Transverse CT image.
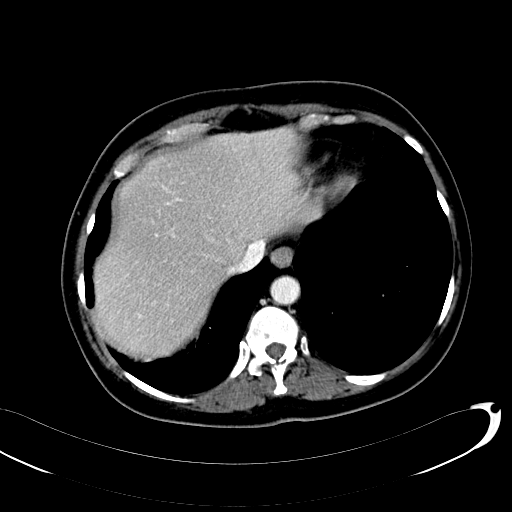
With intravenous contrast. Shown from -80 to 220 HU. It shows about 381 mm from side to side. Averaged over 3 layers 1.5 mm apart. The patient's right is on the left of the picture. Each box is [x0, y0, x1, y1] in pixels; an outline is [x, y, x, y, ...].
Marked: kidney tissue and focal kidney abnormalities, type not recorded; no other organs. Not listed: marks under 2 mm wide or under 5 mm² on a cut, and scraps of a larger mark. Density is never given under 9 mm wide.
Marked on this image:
No kidney is on this slice, which lies about 6 cm above the level of the kidneys.